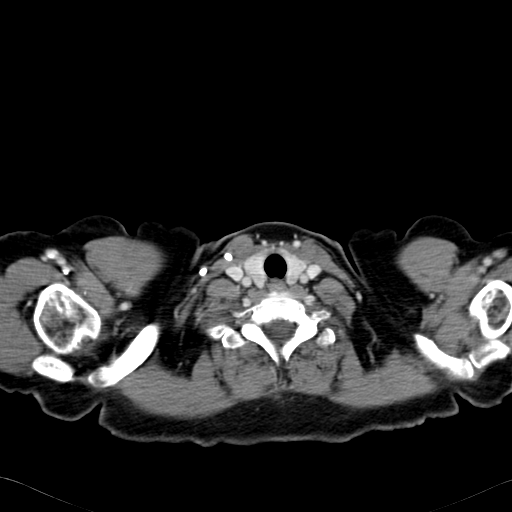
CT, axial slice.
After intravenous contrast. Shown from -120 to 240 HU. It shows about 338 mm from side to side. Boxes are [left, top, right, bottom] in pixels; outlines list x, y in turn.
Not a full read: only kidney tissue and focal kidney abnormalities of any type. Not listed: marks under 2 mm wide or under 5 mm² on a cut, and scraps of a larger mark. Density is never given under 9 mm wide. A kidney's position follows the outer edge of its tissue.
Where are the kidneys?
This slice is about 24 cm above the level of the kidneys and shows no kidney.
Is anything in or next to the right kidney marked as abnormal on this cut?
No.
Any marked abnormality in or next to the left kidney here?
No.